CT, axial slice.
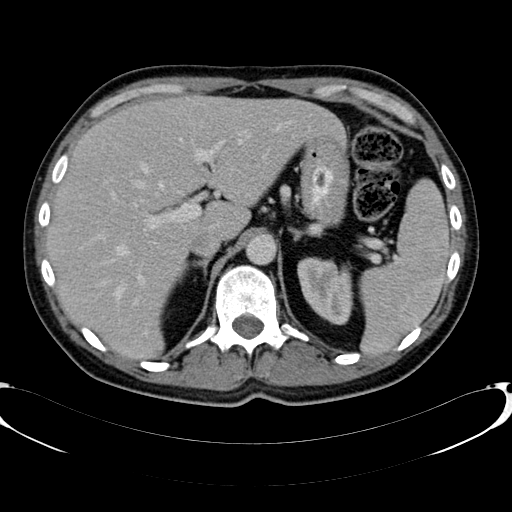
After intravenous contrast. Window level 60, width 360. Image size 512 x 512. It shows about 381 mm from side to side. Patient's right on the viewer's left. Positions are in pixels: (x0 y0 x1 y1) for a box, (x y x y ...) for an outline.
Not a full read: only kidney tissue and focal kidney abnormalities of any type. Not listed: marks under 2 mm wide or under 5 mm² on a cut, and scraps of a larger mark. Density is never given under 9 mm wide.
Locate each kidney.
The right kidney ends at about this level. The left renal parenchyma is at (295 256 354 327), cut through its upper pole.
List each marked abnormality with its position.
No focal abnormality is marked in the left kidney on this image.